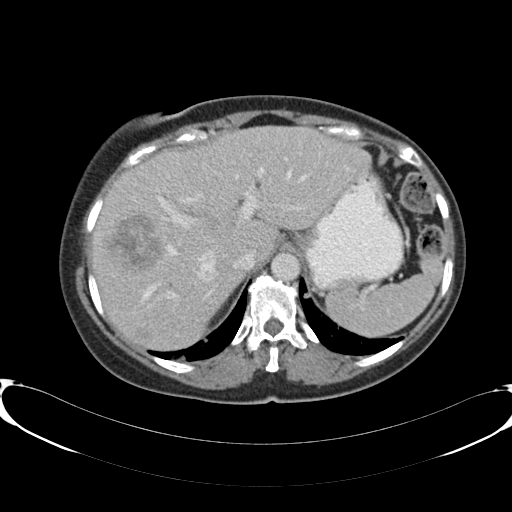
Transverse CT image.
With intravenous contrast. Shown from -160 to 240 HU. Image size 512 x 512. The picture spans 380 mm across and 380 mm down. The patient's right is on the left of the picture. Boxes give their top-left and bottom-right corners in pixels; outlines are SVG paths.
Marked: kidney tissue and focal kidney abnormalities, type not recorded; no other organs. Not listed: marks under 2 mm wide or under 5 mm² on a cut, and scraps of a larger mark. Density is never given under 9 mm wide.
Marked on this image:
The slice lies above the level of the kidneys, by less than 3 cm; no kidney tissue is cut.